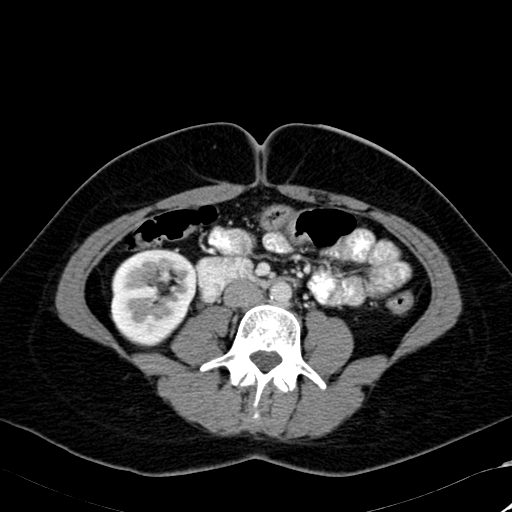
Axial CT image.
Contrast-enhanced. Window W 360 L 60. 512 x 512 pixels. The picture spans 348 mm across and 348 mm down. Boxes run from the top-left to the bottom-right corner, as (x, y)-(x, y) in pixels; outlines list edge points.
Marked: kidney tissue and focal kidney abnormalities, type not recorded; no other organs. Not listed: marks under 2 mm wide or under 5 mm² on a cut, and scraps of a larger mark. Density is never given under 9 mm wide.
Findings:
Right kidney tissue: (109, 248)-(198, 347). The left kidney is not seen on this cut.
The right kidney shows no marked lesion here.